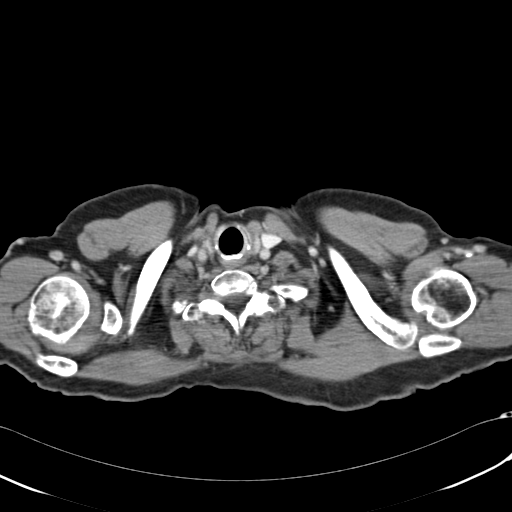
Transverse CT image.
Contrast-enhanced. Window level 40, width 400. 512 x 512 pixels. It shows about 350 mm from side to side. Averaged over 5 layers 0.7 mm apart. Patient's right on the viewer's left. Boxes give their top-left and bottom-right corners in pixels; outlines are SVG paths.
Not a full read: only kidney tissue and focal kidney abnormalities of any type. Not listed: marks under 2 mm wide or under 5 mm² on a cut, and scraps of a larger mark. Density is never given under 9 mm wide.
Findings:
This slice is about 27 cm above the level of the kidneys and shows no kidney.